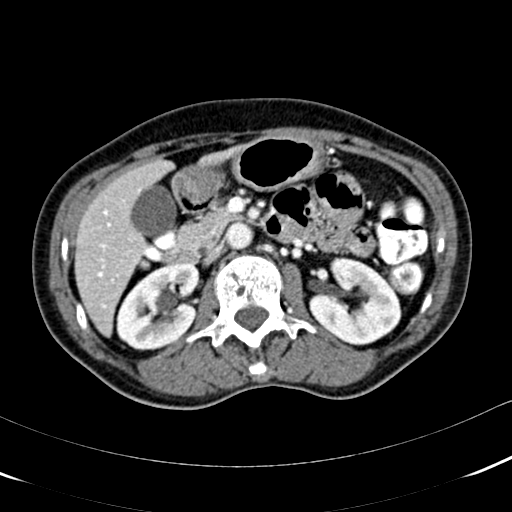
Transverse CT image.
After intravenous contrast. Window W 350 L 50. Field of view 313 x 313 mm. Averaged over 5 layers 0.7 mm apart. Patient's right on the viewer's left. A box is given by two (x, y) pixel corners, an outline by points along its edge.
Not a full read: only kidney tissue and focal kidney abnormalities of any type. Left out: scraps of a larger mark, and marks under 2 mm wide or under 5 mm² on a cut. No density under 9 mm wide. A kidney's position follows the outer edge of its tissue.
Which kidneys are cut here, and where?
Right kidney tissue: outline (177, 264) (192, 264) (195, 266) (194, 268) (199, 274) (198, 284) (195, 289) (190, 293) (183, 293) (182, 288) (178, 285) (175, 285) (173, 287) (169, 284) (156, 298) (154, 302) (155, 310) (157, 312) (155, 315) (154, 319) (156, 321) (163, 321) (165, 319) (169, 319) (180, 306) (191, 306) (196, 311) (195, 319) (183, 335) (170, 344) (164, 345) (156, 349) (134, 349) (125, 341) (122, 340) (119, 335) (118, 314) (120, 311) (120, 307) (123, 305) (129, 293) (147, 276) (164, 266). Left kidney tissue: (307, 256)-(403, 347).
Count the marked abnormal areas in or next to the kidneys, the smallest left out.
One.
- 14 mm abnormality of the right kidney, at (154, 291)-(179, 312); average density 20 HU, close to water in density, lower than the kidney tissue beside it (about 145 HU).
The left kidney shows no marked abnormality here.